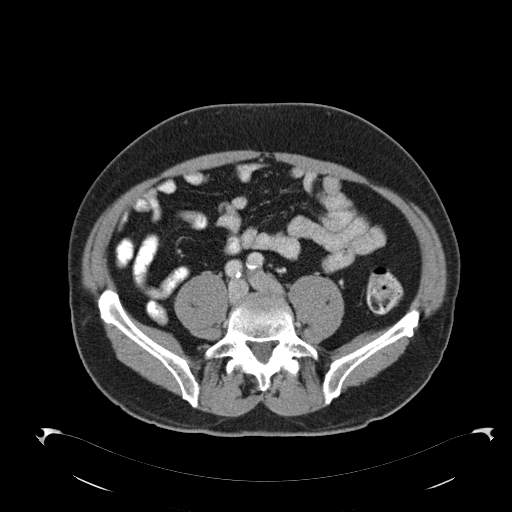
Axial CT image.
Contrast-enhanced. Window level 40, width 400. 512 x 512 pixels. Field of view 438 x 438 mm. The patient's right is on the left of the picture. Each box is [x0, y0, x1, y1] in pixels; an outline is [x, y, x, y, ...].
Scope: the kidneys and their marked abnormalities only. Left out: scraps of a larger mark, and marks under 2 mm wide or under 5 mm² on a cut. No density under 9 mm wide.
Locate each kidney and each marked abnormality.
The slice lies below the level of the kidneys, by roughly 3 cm; no kidney tissue is cut.